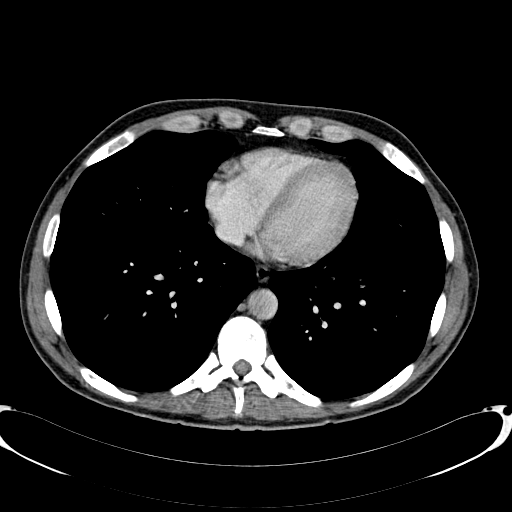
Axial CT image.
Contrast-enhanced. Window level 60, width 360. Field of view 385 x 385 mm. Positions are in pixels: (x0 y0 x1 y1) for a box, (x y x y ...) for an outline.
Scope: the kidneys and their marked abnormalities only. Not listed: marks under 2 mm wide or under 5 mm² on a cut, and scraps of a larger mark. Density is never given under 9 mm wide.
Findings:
This slice is roughly 10 cm above the level of the kidneys and shows no kidney.